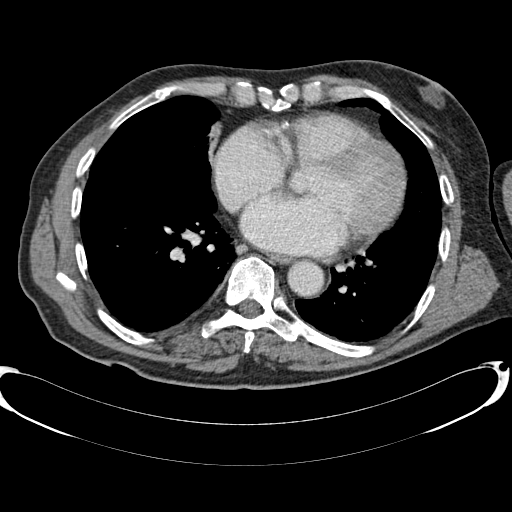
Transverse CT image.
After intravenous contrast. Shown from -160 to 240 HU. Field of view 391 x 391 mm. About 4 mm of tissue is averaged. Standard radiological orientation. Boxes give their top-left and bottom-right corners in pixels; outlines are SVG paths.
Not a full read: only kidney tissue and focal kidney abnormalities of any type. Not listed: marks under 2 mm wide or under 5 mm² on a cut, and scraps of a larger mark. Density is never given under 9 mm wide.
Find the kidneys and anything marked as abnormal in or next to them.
No kidney is on this slice, which lies about 10 cm above the level of the kidneys.